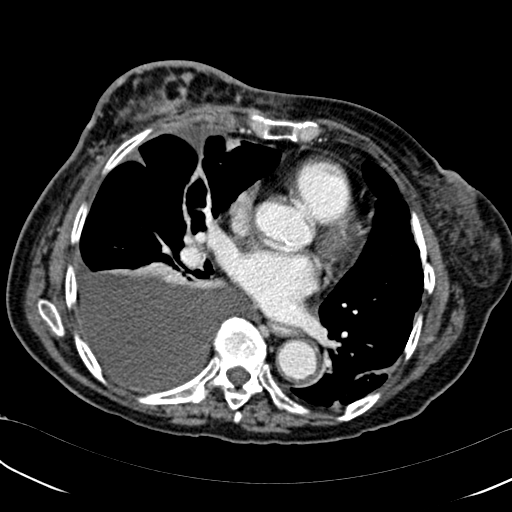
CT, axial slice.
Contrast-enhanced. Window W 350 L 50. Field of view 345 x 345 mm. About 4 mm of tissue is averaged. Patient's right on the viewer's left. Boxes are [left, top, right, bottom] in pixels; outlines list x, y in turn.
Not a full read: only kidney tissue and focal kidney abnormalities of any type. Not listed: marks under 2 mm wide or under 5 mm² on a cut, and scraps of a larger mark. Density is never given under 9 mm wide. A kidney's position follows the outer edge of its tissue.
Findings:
This slice is roughly 10 cm above the level of the kidney and shows no kidney.